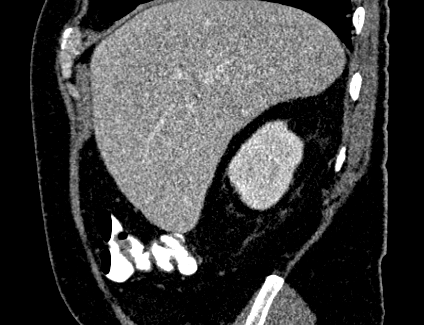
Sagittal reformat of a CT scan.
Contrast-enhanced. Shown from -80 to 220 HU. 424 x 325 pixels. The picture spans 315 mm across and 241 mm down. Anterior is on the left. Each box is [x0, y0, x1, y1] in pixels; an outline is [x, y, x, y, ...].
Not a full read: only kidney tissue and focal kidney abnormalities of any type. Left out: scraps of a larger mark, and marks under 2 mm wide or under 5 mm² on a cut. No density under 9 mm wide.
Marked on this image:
The right renal parenchyma is at [225, 120, 305, 212].
The right kidney shows no marked abnormality here.